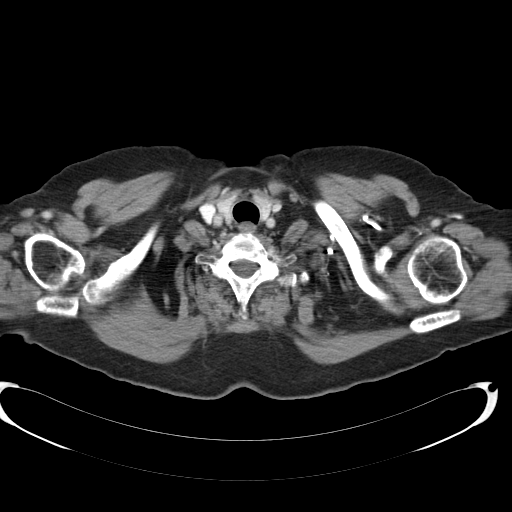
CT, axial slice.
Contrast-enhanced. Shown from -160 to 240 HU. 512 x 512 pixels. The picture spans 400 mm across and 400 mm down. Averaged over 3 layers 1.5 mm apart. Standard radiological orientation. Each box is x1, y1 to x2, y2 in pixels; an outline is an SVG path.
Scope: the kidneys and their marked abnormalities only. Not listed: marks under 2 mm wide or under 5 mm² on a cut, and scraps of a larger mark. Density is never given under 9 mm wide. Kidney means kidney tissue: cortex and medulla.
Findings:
This slice is about 30 cm above the level of the kidneys and shows no kidney.